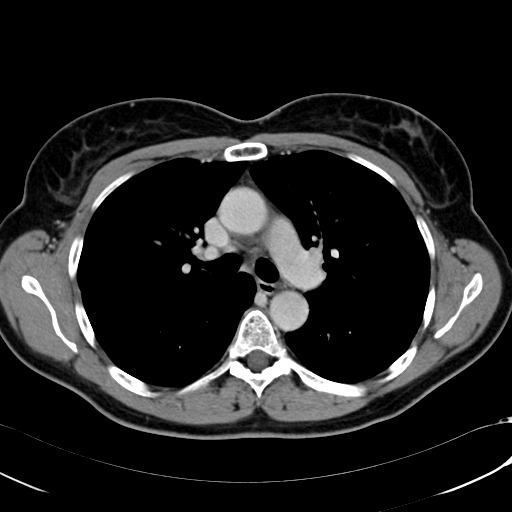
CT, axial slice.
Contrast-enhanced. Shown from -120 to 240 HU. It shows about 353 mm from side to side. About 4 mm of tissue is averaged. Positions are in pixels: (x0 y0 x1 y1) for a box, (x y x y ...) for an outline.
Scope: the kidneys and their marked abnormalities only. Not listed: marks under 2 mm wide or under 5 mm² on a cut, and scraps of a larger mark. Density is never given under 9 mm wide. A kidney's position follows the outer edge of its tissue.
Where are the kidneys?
No kidney is on this slice, which lies roughly 16 cm above the level of the kidneys.
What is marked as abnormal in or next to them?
None.